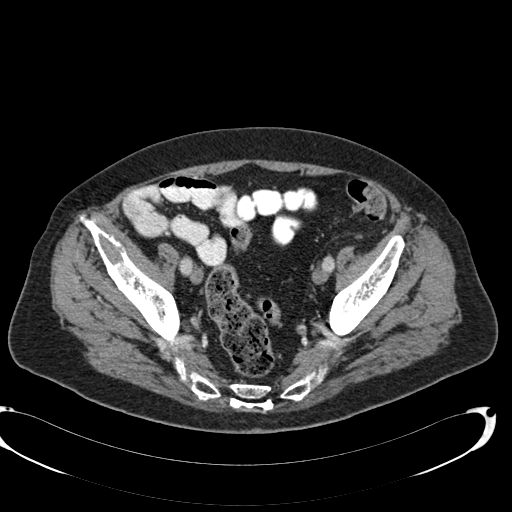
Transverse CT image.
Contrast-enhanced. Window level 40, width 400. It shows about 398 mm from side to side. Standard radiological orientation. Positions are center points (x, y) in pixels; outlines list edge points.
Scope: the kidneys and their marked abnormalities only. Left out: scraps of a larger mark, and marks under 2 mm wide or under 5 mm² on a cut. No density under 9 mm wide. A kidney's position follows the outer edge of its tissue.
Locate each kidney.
The slice lies below the level of the kidneys, by about 13 cm; no kidney tissue is cut.
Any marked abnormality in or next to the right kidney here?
No.
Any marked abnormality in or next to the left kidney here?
No.